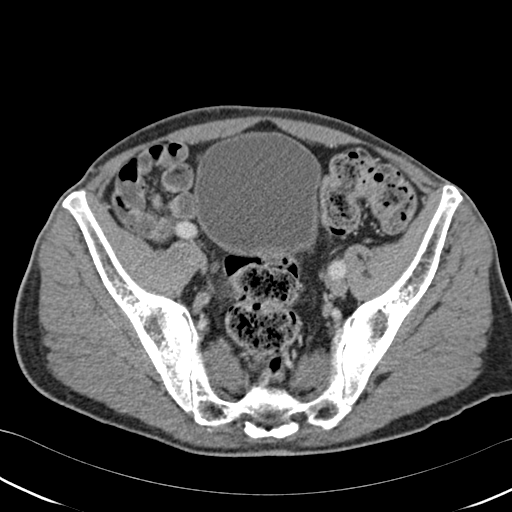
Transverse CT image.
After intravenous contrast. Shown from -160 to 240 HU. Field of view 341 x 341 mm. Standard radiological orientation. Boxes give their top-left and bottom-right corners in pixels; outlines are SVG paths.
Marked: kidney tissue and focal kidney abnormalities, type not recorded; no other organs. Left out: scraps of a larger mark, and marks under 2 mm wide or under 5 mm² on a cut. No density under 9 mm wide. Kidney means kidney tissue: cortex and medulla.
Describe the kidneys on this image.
This slice is roughly 12 cm below the level of the kidneys and shows no kidney.